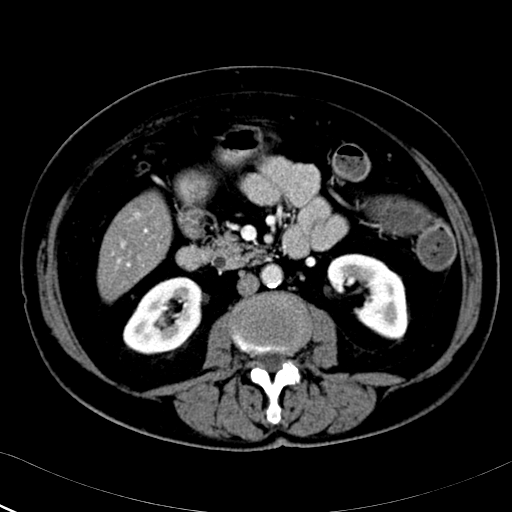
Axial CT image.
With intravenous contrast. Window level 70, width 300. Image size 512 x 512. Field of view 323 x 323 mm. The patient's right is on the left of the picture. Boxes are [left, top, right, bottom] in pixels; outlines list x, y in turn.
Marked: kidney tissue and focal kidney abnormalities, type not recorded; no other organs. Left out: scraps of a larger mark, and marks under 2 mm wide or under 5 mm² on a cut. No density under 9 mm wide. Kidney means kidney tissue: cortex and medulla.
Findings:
The right renal parenchyma is at [121, 276, 203, 355]. The left renal parenchyma is at [326, 252, 409, 339], cut through its mid portion.
No focal lesion is recorded in either kidney on this cut.